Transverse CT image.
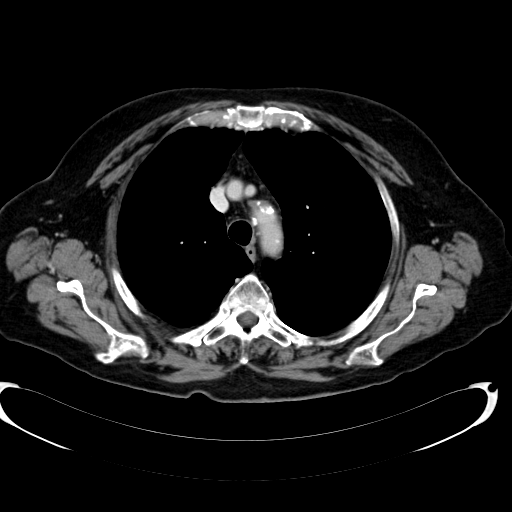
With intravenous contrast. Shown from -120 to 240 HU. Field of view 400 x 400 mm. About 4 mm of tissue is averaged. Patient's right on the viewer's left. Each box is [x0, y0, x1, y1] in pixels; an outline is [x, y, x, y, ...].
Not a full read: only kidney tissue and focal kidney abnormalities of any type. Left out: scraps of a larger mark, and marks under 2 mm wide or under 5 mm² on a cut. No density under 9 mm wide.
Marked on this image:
No kidney is on this slice, which lies about 24 cm above the level of the kidneys.